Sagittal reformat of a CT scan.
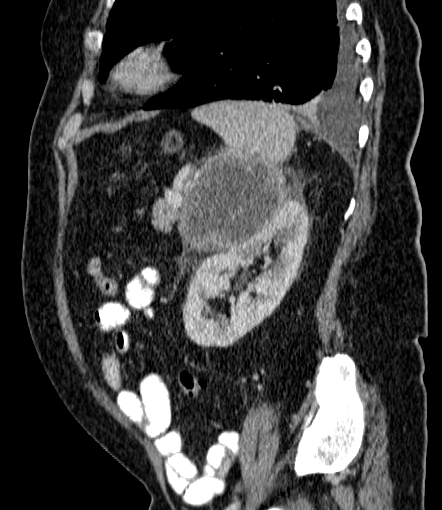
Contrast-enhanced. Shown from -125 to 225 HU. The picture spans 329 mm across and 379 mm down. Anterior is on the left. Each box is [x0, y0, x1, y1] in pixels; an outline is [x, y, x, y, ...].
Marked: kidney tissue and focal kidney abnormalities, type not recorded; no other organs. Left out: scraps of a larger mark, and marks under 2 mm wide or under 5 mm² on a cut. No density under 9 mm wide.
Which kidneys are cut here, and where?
Left kidney tissue: outline [285, 202, 296, 202, 300, 206, 304, 206, 307, 210, 308, 218, 310, 220, 308, 240, 304, 247, 302, 262, 300, 264, 298, 274, 294, 282, 283, 297, 282, 302, 272, 312, 272, 314, 269, 315, 263, 322, 249, 331, 242, 339, 234, 343, 231, 347, 199, 347, 186, 334, 185, 324, 183, 322, 183, 307, 188, 297, 189, 286, 192, 283, 193, 279, 196, 277, 196, 274, 200, 269, 201, 264, 207, 258, 211, 258, 214, 254, 226, 254, 228, 250, 237, 248, 241, 244, 245, 244, 252, 236, 272, 220, 276, 208, 279, 205, 282, 206].
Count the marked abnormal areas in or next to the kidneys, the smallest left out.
One.
Mass next to the left kidney, 8.4 x 6.5 cm, outline [224, 151, 242, 151, 251, 157, 254, 157, 262, 163, 273, 167, 281, 177, 283, 183, 283, 191, 276, 207, 272, 221, 254, 236, 247, 238, 234, 248, 218, 248, 216, 250, 203, 250, 201, 248, 197, 248, 191, 242, 187, 241, 187, 236, 181, 221, 186, 207, 191, 185, 200, 166, 215, 155, 222, 153]; more likely arising from the adrenal gland than from the kidney; mean about 30 HU, darker than the nearby kidney tissue (about 105 HU).